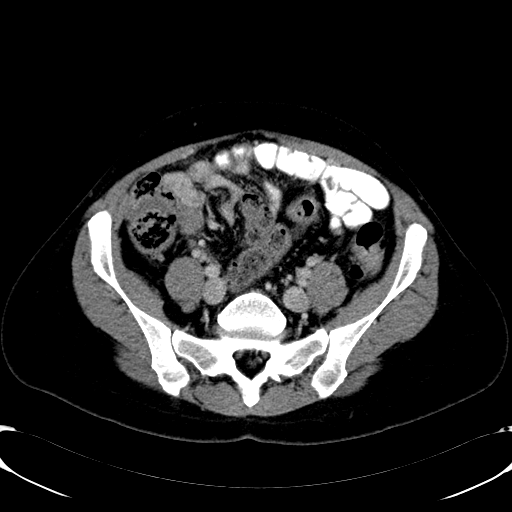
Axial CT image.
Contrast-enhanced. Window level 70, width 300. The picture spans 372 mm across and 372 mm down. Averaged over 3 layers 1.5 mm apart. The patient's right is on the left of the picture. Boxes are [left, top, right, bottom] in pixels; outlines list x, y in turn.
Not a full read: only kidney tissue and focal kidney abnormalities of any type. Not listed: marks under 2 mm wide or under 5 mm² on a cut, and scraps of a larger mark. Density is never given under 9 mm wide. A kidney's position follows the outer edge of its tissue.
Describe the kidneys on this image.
This slice is roughly 5 cm below the level of the kidneys and shows no kidney.